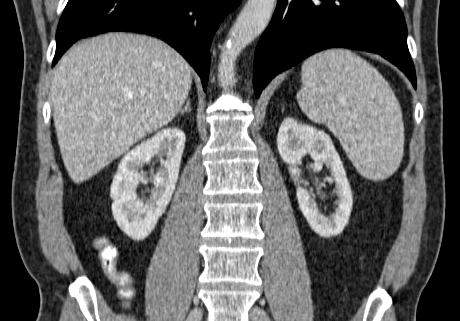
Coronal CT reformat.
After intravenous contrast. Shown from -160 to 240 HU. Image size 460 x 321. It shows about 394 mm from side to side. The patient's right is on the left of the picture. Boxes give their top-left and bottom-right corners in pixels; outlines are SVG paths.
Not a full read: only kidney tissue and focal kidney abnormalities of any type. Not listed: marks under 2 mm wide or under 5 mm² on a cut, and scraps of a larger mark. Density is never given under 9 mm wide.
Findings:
The right renal parenchyma is at x1=108 y1=124 x2=188 y2=240. The left renal parenchyma is at x1=275 y1=115 x2=354 y2=239.
No focal abnormality is recorded in either kidney on this cut.